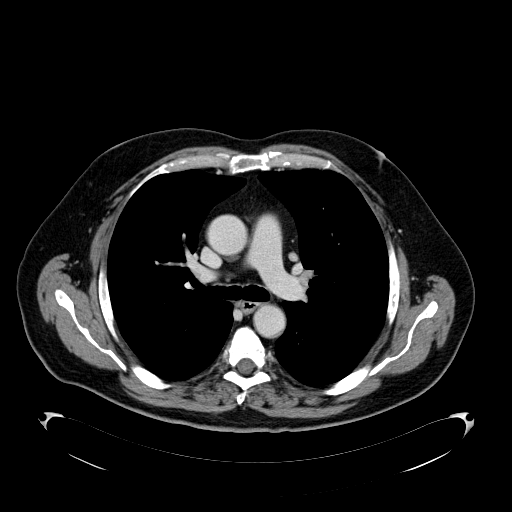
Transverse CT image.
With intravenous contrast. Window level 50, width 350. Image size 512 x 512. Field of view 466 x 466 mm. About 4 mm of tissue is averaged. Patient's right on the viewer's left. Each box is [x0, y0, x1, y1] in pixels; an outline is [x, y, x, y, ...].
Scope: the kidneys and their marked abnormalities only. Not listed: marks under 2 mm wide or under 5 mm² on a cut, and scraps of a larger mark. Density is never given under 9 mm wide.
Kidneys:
This slice is about 20 cm above the level of the kidneys and shows no kidney.